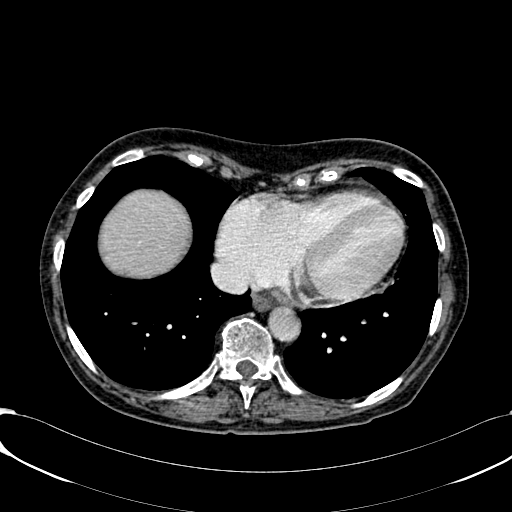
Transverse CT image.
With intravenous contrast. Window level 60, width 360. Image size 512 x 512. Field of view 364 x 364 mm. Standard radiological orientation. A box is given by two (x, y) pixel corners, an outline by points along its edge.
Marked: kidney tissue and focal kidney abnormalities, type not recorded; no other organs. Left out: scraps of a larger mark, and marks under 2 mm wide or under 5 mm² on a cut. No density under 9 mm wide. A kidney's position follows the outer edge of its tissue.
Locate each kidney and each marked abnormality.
No kidney is on this slice, which lies roughly 9 cm above the level of the kidneys.